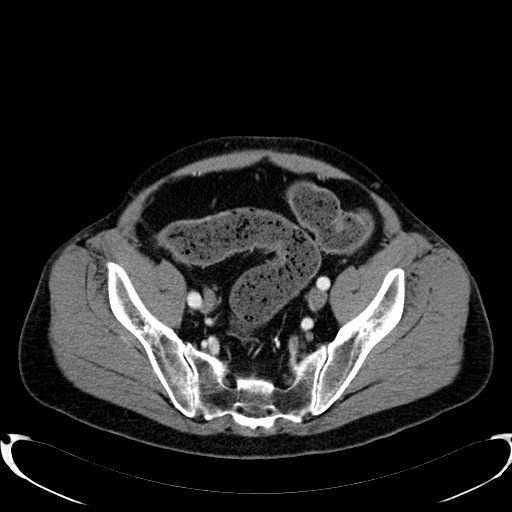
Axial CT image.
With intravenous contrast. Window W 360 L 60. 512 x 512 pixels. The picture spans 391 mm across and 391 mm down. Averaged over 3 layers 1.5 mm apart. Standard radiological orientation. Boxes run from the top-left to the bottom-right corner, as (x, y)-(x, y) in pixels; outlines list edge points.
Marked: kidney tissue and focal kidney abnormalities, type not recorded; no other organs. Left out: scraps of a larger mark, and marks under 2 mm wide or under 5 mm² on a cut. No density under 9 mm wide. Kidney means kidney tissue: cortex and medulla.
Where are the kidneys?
The slice lies below the level of the kidney, by about 10 cm; no kidney tissue is cut.
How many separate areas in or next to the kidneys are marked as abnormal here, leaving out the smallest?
None.